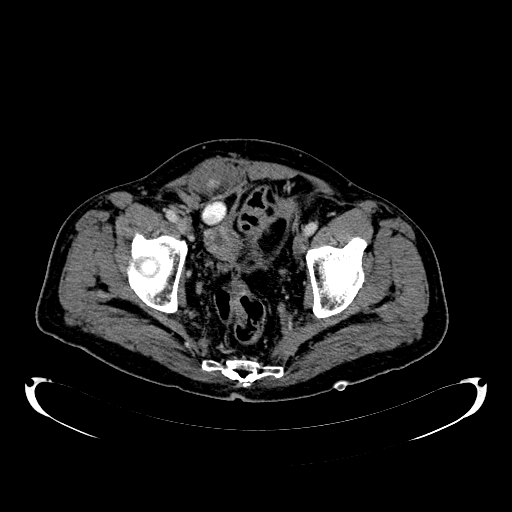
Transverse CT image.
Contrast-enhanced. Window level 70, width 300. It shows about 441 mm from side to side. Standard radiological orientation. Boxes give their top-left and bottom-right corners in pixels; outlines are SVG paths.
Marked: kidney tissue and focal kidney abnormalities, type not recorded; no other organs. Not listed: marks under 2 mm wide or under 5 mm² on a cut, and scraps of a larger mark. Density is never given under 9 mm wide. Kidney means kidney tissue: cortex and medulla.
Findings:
The slice lies below the level of the kidneys, by roughly 9 cm; no kidney tissue is cut.